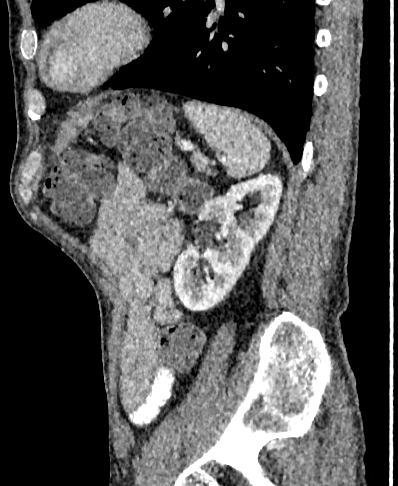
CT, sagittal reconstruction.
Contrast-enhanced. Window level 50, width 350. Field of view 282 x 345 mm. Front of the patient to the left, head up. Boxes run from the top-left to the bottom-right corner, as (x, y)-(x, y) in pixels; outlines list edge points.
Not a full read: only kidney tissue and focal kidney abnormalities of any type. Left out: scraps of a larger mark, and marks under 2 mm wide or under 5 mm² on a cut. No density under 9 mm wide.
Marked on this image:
Left kidney tissue: outline (261, 174) (277, 176) (282, 183) (281, 201) (274, 219) (258, 245) (254, 248) (247, 267) (242, 272) (240, 278) (231, 289) (226, 298) (215, 307) (204, 310) (202, 312) (196, 313) (192, 310) (187, 309) (180, 301) (173, 284) (173, 270) (175, 268) (175, 264) (180, 254) (186, 249) (188, 241) (192, 241) (190, 244) (196, 247) (197, 250) (201, 253) (207, 247) (220, 247) (225, 242) (221, 237) (221, 228) (212, 220) (202, 219) (202, 210) (213, 198) (225, 195) (233, 185) (242, 183).
No focal lesion is recorded in the left kidney on this cut.